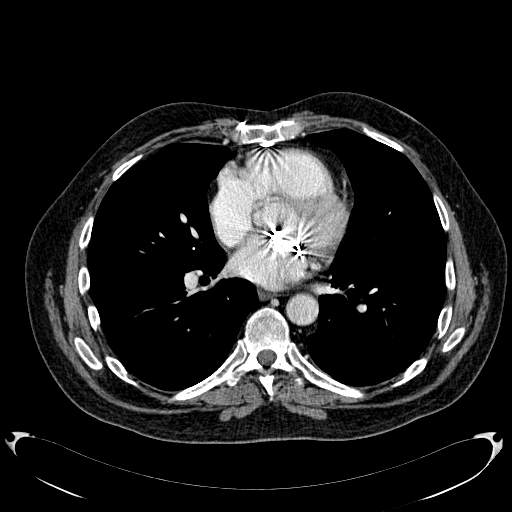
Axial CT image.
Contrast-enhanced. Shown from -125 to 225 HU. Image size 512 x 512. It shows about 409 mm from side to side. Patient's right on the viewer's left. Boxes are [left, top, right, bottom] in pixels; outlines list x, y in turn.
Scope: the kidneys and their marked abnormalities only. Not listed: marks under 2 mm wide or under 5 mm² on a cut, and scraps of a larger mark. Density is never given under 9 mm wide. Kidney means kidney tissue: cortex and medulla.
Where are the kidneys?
This slice is about 9 cm above the level of the kidneys and shows no kidney.
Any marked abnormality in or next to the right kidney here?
No.
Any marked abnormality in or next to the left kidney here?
No.